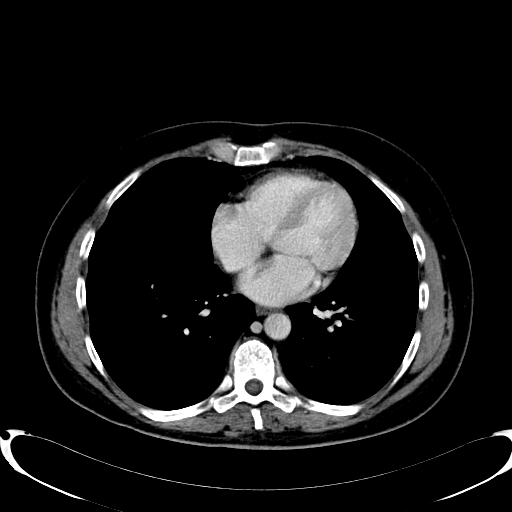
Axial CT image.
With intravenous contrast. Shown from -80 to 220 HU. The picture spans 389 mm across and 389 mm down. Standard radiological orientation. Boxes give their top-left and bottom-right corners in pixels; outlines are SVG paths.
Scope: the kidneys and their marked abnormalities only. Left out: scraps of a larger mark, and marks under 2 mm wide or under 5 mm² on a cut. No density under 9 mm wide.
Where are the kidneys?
The slice lies above the level of the kidneys, by about 9 cm; no kidney tissue is cut.
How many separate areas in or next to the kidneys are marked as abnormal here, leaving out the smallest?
None.